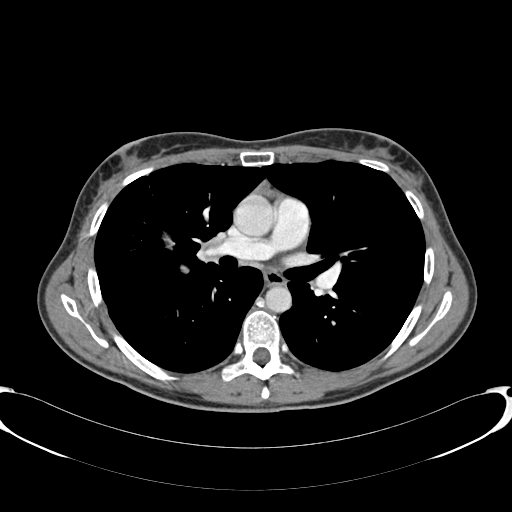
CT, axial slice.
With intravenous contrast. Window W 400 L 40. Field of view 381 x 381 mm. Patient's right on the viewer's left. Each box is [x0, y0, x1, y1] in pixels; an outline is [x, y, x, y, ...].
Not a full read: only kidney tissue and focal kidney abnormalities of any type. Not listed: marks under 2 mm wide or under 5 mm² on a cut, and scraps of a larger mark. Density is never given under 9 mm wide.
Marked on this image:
No kidney is on this slice, which lies roughly 13 cm above the level of the kidneys.